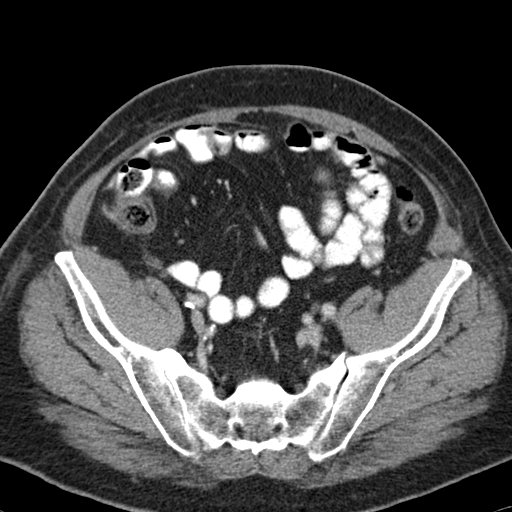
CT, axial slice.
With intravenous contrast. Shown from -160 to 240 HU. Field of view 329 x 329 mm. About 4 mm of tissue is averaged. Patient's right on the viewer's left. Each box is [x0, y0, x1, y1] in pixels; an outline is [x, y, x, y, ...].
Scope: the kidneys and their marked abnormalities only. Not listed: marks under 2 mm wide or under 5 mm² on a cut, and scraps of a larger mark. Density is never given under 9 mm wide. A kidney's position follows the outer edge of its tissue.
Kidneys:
The slice lies below the level of the kidneys, by roughly 8 cm; no kidney tissue is cut.